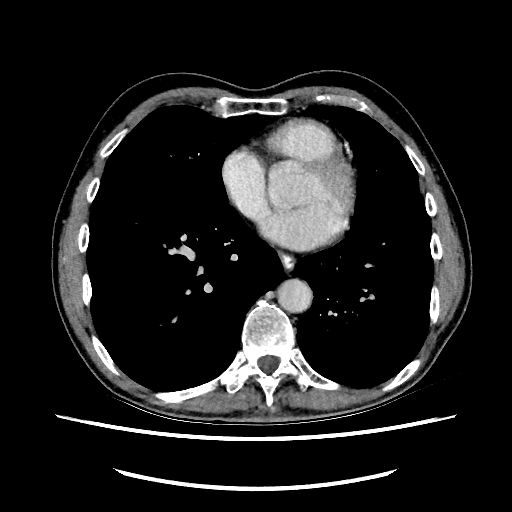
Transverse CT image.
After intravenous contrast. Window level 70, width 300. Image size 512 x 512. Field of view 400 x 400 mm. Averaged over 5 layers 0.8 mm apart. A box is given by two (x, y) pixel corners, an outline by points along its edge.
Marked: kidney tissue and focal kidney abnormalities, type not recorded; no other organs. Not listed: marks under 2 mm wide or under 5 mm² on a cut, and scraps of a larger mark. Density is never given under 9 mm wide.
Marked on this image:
The slice lies above the level of the kidneys, by about 8 cm; no kidney tissue is cut.